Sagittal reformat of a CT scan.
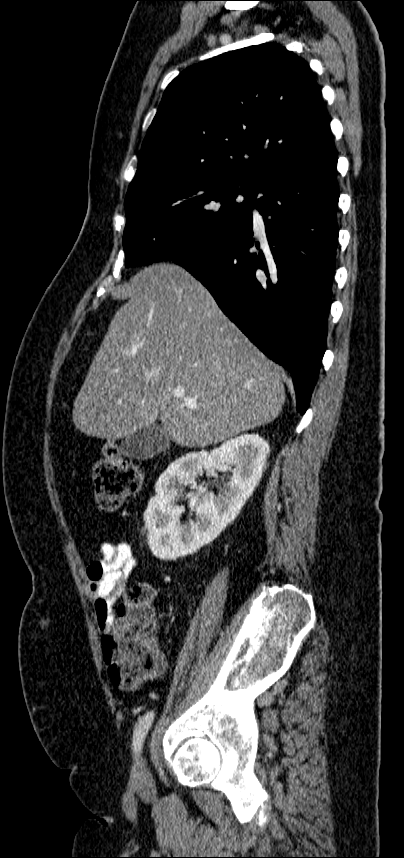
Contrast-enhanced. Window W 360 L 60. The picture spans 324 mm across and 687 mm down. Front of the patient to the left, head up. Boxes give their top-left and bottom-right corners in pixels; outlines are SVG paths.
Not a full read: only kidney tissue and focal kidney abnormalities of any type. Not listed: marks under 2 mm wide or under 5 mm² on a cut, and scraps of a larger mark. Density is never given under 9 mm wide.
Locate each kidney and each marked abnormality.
Right kidney tissue: outline M242 434H255L269 444L268 447L270 452L264 462L262 477L256 486L255 491L247 498L246 502L241 507L234 519L225 525L210 542L200 549H198L194 553H190L180 558H175L173 560H164L155 555L147 538L150 534L147 532V526L144 525V513L146 512V508L150 500L153 499L157 491V485L160 476L186 453H192L198 449H202L204 451H212L215 448L225 444L229 440Z.
No focal abnormality is marked in the right kidney on this image.